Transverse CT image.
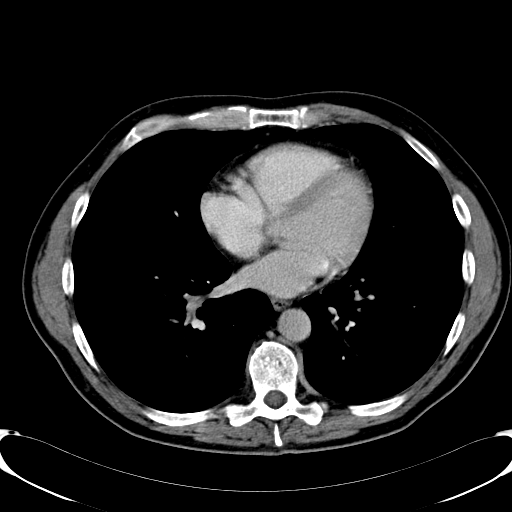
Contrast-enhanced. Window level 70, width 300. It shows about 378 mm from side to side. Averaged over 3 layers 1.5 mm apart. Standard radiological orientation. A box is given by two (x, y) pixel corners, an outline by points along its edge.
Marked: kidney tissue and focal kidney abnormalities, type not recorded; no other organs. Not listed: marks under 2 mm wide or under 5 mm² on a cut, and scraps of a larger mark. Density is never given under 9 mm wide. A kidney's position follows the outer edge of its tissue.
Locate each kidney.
The slice lies above the level of the kidney, by roughly 11 cm; no kidney tissue is cut.
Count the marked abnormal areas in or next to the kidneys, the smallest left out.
None.